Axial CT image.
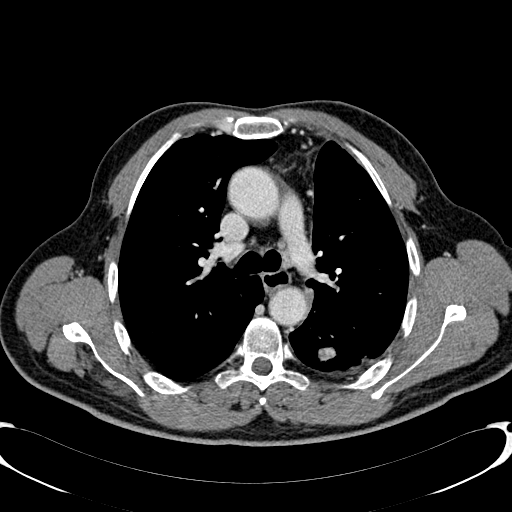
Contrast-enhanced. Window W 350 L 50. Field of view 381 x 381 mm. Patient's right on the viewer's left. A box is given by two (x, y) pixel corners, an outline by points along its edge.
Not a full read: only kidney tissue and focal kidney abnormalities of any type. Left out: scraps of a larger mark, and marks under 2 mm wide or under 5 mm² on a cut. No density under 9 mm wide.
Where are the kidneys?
The slice lies above the level of the kidneys, by roughly 19 cm; no kidney tissue is cut.
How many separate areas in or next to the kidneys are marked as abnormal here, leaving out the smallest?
None.